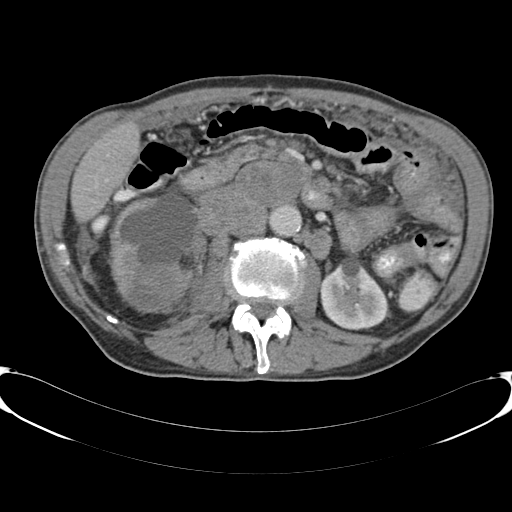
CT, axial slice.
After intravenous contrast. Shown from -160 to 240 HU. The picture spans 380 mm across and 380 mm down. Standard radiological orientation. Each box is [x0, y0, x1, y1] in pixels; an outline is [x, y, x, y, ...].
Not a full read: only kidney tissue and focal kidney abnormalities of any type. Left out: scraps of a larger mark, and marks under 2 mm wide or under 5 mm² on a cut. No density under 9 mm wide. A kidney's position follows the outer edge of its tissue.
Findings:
Right kidney tissue: outline [143, 198, 152, 199, 152, 207, 145, 214, 128, 218, 119, 230, 121, 237, 126, 243, 134, 249, 137, 257, 142, 262, 149, 266, 155, 267, 151, 271, 151, 272, 154, 277, 160, 282, 164, 284, 173, 283, 174, 276, 172, 271, 168, 267, 174, 266, 174, 264, 182, 265, 185, 268, 189, 269, 193, 274, 182, 300, 167, 309, 165, 308, 164, 310, 143, 310, 154, 307, 159, 302, 158, 294, 154, 290, 144, 285, 137, 285, 133, 287, 128, 293, 128, 300, 123, 296, 115, 282, 111, 265, 111, 236, 119, 214, 124, 208]. Left kidney tissue: outline [341, 264, 344, 273, 350, 277, 356, 275, 361, 266, 365, 271, 381, 287, 388, 303, 388, 314, 382, 322, 369, 328, 364, 328, 361, 330, 350, 330, 337, 325, 327, 316, 322, 306, 321, 300, 322, 283, 324, 279], at the level of its lower third.
The right kidney has a focal lesion of 24 mm, posterior part, outline [136, 285, 145, 285, 148, 286, 151, 289, 155, 290, 159, 295, 159, 303, 155, 307, 152, 308, 141, 308, 131, 302, 128, 298, 128, 292, 132, 287]; about 20 HU inside.
The right kidney has a focal lesion of 18 mm, at [150, 266, 175, 285]; average density 35 HU, similar to the adjacent parenchyma (40 HU).
The left kidney has a focal lesion of 15 mm, anterior part, at [341, 256, 361, 278]; about 5 HU inside, near water density.